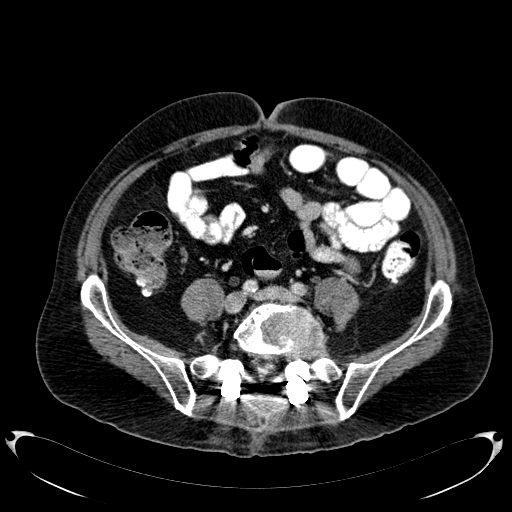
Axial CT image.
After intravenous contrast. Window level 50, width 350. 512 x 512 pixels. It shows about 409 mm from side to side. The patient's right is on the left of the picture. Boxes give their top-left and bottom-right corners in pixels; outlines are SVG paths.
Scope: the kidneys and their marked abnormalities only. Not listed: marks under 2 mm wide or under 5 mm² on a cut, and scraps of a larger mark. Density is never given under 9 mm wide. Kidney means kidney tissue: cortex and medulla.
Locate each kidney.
This slice is about 6 cm below the level of the kidneys and shows no kidney.
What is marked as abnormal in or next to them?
None.